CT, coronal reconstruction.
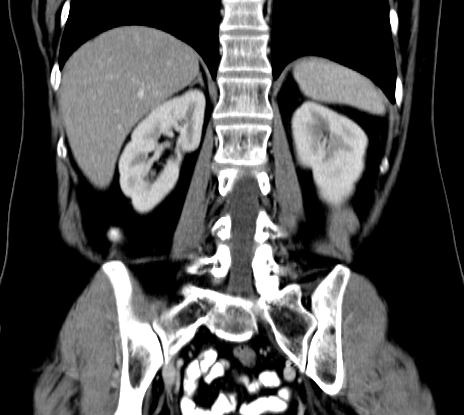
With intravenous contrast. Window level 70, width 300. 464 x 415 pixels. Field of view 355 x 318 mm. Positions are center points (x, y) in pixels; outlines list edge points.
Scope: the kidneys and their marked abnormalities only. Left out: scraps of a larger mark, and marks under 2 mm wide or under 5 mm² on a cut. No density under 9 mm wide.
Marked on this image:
Right kidney tissue: outline (193, 90) (201, 92) (206, 98) (204, 123) (202, 126) (200, 142) (197, 148) (191, 153) (183, 153) (180, 156) (178, 177) (171, 191) (151, 211) (140, 212) (134, 208) (131, 200) (125, 195) (120, 186) (120, 157) (124, 149) (130, 142) (133, 132) (137, 126) (152, 111) (167, 101) (182, 96) (185, 93). Left kidney tissue: outline (306, 102) (321, 104) (336, 113) (344, 115) (348, 119) (357, 124) (366, 135) (367, 149) (366, 156) (364, 159) (364, 168) (362, 175) (355, 185) (354, 191) (349, 199) (342, 204) (330, 204) (321, 197) (314, 180) (312, 171) (309, 168) (300, 164) (296, 156) (292, 122) (295, 112).
No focal abnormality is marked in either kidney on this image.